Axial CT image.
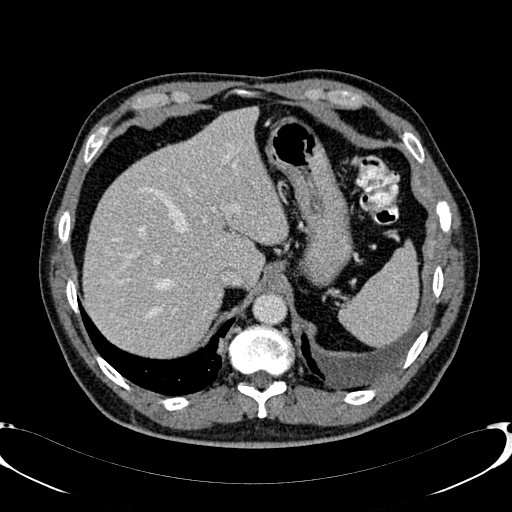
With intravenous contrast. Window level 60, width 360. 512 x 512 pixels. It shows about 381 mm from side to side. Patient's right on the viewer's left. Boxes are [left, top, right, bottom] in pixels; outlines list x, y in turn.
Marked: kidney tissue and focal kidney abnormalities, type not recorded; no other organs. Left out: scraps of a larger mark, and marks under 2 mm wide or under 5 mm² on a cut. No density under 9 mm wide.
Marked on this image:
This slice is about 4 cm above the level of the kidneys and shows no kidney.